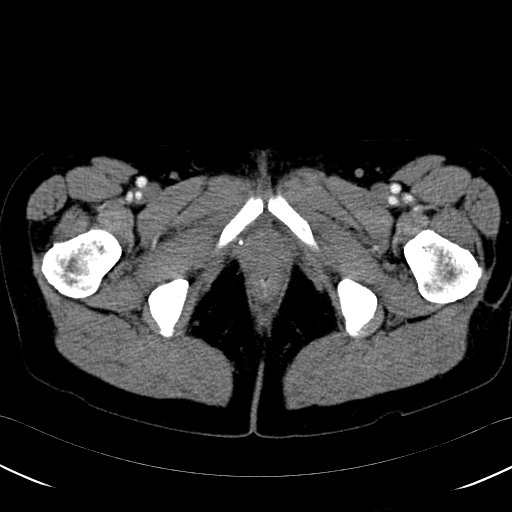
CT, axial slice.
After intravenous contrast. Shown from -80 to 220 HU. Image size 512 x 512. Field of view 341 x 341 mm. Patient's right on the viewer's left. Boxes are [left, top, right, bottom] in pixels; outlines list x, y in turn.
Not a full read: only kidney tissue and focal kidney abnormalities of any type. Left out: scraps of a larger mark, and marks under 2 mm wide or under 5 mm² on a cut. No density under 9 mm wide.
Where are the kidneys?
No kidney is on this slice, which lies about 22 cm below the level of the kidneys.
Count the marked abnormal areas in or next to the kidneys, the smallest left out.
None.